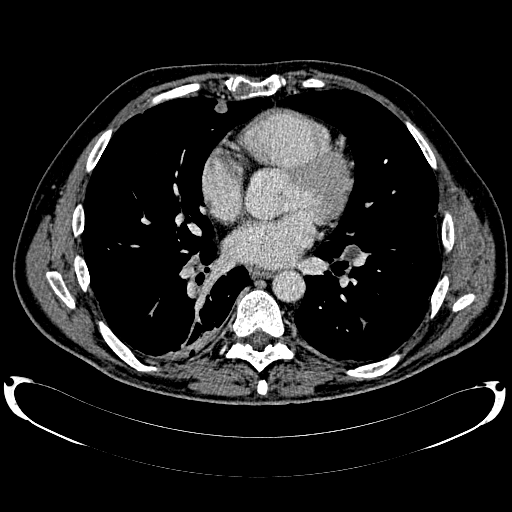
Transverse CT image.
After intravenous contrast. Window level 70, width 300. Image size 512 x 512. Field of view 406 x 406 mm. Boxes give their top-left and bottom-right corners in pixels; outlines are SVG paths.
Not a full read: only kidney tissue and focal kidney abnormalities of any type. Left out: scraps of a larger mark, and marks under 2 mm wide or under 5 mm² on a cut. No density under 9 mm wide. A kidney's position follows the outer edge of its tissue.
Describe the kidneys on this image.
No kidney is on this slice, which lies about 12 cm above the level of the kidneys.